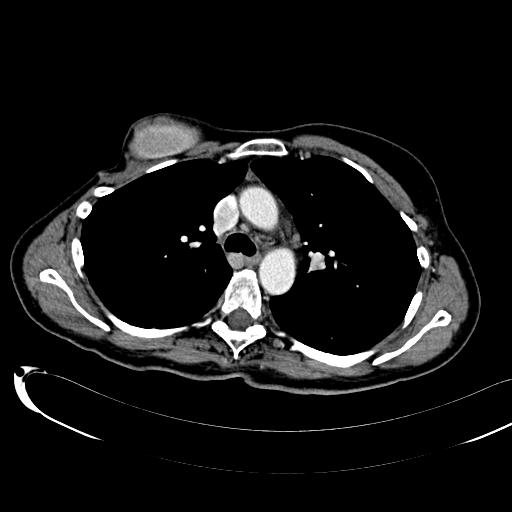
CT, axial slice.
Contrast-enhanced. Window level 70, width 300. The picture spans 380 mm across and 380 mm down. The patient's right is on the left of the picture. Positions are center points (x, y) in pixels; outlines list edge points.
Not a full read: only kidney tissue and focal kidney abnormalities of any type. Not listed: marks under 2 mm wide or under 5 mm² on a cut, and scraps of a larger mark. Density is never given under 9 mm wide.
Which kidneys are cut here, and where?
This slice is roughly 15 cm above the level of the kidneys and shows no kidney.
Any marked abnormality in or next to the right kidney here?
No.
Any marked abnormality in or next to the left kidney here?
No.